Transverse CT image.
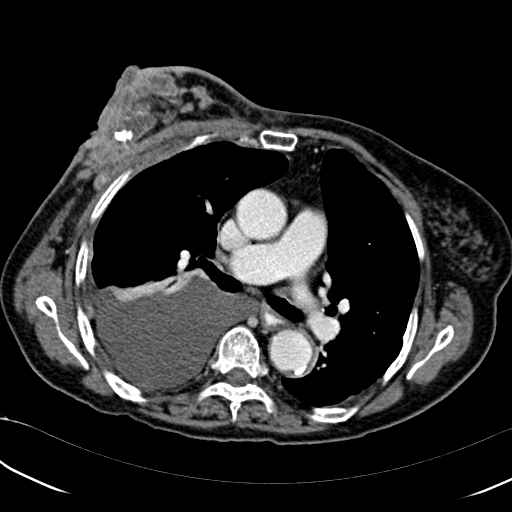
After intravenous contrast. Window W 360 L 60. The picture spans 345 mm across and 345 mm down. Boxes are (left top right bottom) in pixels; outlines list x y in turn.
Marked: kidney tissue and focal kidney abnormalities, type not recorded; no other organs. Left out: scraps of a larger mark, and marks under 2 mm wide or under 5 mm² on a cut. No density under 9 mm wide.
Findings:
The slice lies above the level of the kidney, by roughly 13 cm; no kidney tissue is cut.